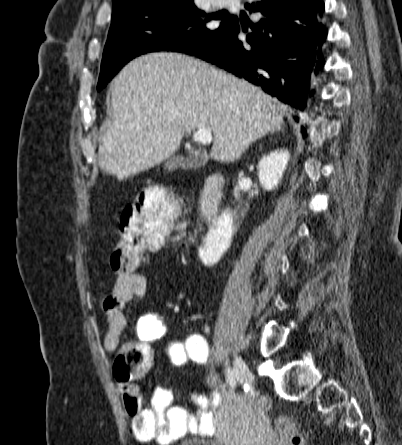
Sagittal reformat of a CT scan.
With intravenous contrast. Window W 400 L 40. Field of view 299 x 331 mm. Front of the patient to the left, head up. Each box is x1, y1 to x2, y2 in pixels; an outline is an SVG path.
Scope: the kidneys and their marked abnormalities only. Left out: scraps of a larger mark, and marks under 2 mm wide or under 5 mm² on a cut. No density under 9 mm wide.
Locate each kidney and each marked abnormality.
Right kidney tissue: in two parts, outline M223 216H231L235 224V230L232 239L230 241V244L217 264H203V262L200 259L199 249L204 243V238L207 235V232L211 229L218 218H221Z and outline M283 147L287 149L290 154L288 165L282 175L281 181L278 183L277 187L272 190H266L262 187L260 182V162L267 156L266 154L267 153H270L277 149H281Z.
The right kidney shows no marked abnormality here.